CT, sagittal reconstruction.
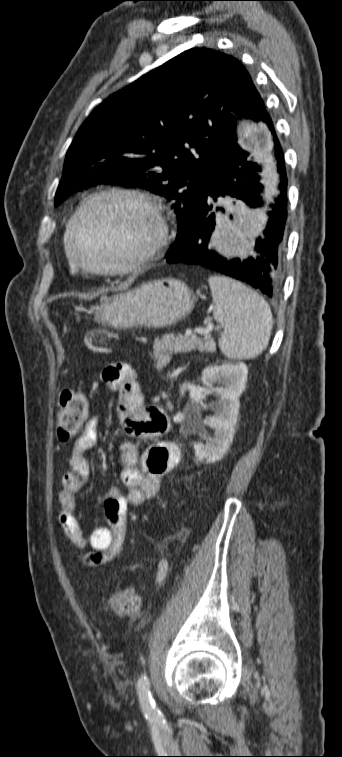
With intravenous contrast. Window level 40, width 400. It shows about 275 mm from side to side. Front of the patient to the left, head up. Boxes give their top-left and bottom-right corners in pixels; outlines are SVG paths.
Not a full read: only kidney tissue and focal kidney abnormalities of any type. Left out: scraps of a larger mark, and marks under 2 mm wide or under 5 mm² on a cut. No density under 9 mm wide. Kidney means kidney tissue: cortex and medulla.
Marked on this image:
The left renal parenchyma is at x1=192 y1=360 x2=251 y2=466.
No focal abnormality is recorded in the left kidney on this cut.